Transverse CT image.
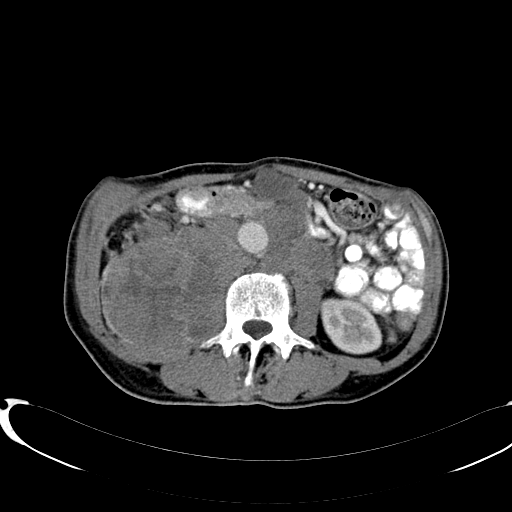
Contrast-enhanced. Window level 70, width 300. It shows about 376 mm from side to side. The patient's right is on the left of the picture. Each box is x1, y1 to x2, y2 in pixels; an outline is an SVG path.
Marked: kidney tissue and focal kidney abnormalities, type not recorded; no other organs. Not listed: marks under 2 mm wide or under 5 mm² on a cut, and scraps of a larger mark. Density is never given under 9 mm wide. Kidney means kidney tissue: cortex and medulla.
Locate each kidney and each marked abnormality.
The right kidney is not seen on this cut. Left kidney tissue: x1=320 y1=298 x2=383 y2=356, cut through its lower third.
No focal abnormality is marked in the left kidney on this image.